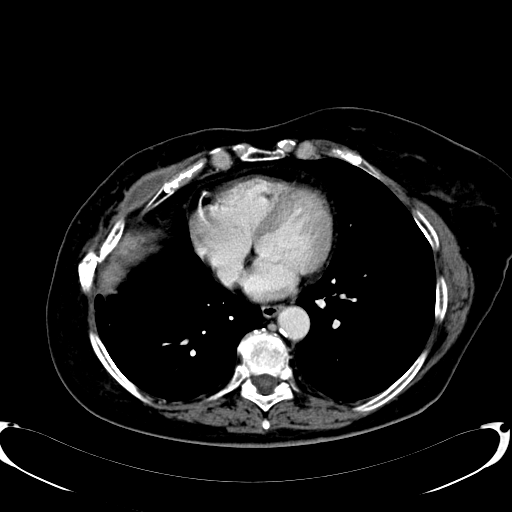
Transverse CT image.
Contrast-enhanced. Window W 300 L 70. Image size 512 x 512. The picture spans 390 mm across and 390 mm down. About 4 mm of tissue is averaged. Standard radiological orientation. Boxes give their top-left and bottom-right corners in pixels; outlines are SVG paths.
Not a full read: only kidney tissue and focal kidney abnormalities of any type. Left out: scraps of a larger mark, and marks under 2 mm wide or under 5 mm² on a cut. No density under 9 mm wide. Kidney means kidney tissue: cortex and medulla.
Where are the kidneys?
The slice lies above the level of the kidney, by about 10 cm; no kidney tissue is cut.
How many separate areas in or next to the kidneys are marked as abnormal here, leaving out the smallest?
None.